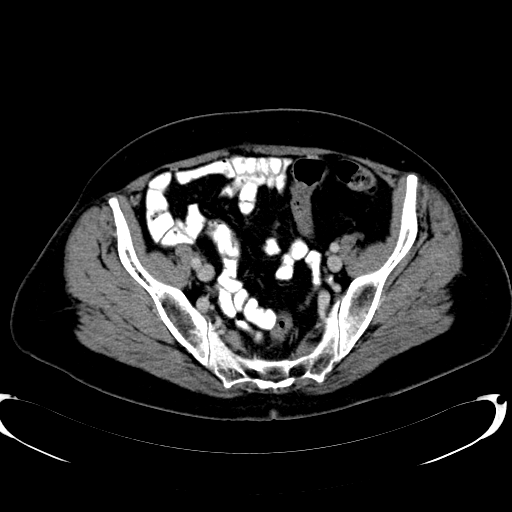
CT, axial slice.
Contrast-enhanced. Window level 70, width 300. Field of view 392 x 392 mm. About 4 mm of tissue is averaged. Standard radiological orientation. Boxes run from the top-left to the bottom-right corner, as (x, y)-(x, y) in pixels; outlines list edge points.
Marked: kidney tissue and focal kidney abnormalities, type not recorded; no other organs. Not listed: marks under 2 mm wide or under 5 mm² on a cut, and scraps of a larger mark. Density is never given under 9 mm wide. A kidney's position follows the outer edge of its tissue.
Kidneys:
This slice is about 9 cm below the level of the kidneys and shows no kidney.